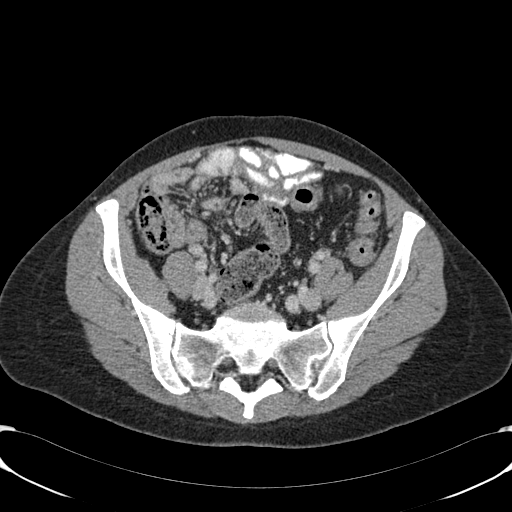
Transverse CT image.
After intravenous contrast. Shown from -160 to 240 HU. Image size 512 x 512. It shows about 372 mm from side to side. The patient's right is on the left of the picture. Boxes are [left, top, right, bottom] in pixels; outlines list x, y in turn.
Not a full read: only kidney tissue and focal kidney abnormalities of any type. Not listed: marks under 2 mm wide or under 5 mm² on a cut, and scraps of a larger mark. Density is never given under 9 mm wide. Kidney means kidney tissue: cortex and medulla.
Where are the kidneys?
No kidney is on this slice, which lies roughly 7 cm below the level of the kidneys.
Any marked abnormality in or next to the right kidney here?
No.
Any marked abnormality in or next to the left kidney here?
No.